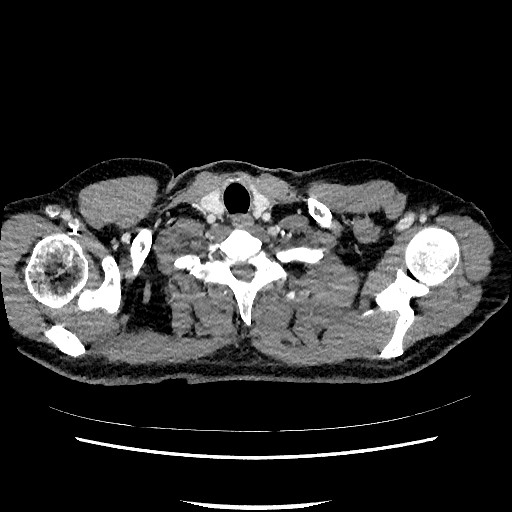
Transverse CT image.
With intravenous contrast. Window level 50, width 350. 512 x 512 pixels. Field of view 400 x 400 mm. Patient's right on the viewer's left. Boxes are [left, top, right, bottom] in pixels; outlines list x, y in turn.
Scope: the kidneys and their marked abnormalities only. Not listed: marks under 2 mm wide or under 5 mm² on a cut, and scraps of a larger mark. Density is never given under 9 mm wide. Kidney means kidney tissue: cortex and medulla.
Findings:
No kidney is on this slice, which lies about 27 cm above the level of the kidneys.